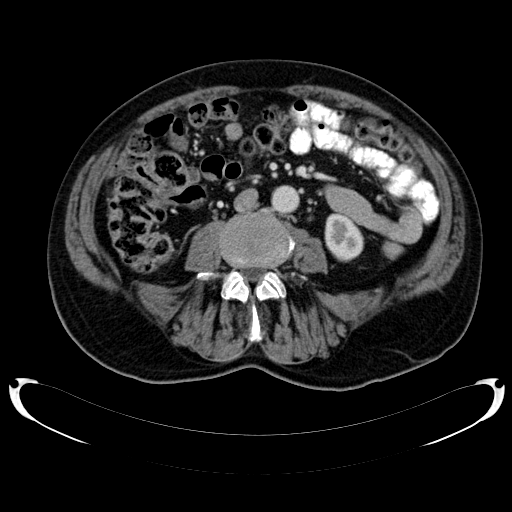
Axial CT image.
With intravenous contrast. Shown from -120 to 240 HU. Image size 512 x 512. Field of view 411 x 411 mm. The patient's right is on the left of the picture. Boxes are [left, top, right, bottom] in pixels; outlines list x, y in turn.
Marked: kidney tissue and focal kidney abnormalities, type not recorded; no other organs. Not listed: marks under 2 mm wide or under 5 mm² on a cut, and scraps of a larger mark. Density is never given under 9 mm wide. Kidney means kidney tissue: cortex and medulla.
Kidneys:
No right kidney on this image. Left kidney tissue: outline [333, 213, 341, 214, 349, 218, 354, 222, 362, 234, 364, 239, 363, 250, 354, 259, 340, 261, 327, 248, 325, 241, 325, 227, 328, 217], at the level of its lower third.
The left kidney shows no marked lesion here.